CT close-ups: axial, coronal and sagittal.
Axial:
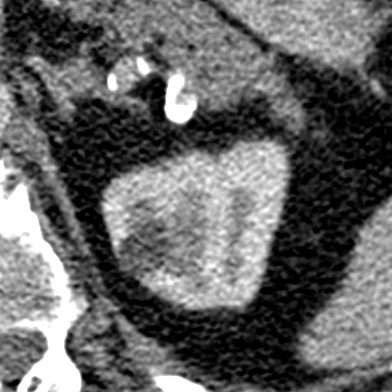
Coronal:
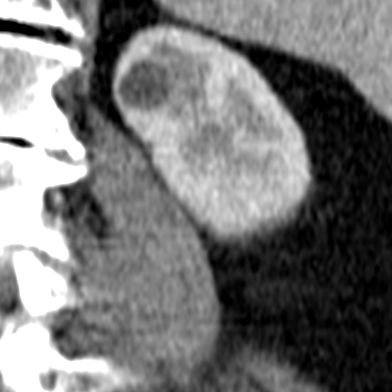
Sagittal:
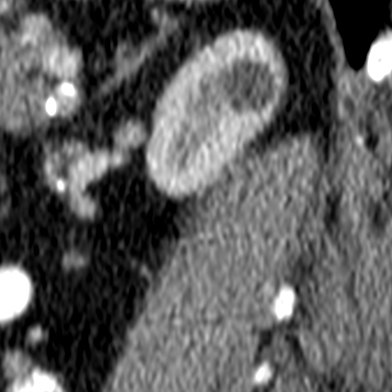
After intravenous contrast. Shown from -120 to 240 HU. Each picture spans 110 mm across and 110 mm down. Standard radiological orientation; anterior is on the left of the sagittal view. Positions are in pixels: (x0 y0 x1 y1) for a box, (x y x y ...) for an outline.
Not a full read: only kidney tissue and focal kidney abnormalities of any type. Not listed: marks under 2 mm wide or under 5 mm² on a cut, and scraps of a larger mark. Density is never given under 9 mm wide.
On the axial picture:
Left kidney tissue: outline (243 143 276 143 281 145 284 151 284 160 289 163 289 183 284 187 282 220 277 224 277 228 273 230 270 238 270 249 266 251 263 277 259 279 258 289 252 295 251 301 244 303 240 308 211 308 209 310 182 308 178 303 166 300 164 296 160 296 155 289 150 289 143 282 146 275 158 270 166 259 168 228 165 220 162 217 156 217 139 227 130 236 123 238 114 246 110 235 110 226 105 221 103 197 106 190 110 188 112 183 117 181 119 176 130 175 132 171 140 171 145 168 157 168 159 164 176 161 178 157 202 157 204 161 218 161 220 157 229 154 237 145), at the level of its upper pole.
| Finding | Site and notes | Size | Density | Location |
|---|---|---|---|---|
| lesion, left kidney | medial part | 20 x 14 mm | about 10 HU inside, close to water in density | (115 215 170 282) |
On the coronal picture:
Left kidney tissue: outline (150 25 183 25 199 35 212 37 223 46 232 47 250 60 284 107 291 113 303 134 311 170 308 193 291 219 236 239 222 237 211 232 198 223 181 206 149 151 126 121 124 115 125 111 129 110 147 114 161 106 168 93 168 76 165 63 160 58 144 57 133 62 125 74 120 76 116 74 118 60 127 45 136 35).
| Finding | Site and notes | Size | Density | Location |
|---|---|---|---|---|
| lesion, left kidney | medial upper pole | 18 x 14 mm | - | (114 55 171 117) |
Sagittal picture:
Left kidney tissue: outline (240 28 256 32 267 38 273 46 279 61 281 76 278 77 262 63 255 62 251 58 238 57 220 75 224 85 223 93 229 101 230 107 242 116 260 110 275 101 276 105 271 118 255 135 254 139 236 155 227 169 209 184 186 195 169 196 152 181 147 169 145 150 154 130 157 106 171 80 190 58 216 37).
| Finding | Site and notes | Size | Density | Location |
|---|---|---|---|---|
| lesion, left kidney | posterior part | 17 x 16 mm | - | (217 55 280 118) |
The lesion at (115 215 170 282) (axial), (114 55 171 117) (coronal) and (217 55 280 118) (sagittal) is one and the same: left kidney, medial upper pole, transverse 15 mm, AP 18 mm, craniocaudal 17 mm.